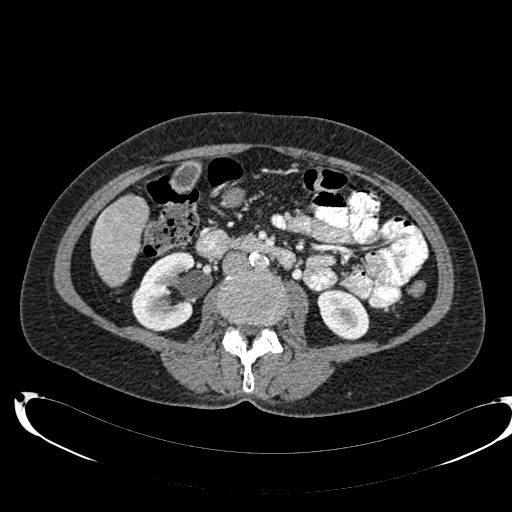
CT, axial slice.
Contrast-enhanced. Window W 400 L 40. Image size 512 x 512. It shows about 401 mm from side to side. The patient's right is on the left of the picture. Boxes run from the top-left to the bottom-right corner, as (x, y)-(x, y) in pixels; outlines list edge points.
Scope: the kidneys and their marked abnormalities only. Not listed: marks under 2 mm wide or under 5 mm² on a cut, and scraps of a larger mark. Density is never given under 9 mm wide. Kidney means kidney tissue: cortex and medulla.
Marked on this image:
Right kidney tissue: outline (179, 253) (187, 253) (193, 258) (193, 267) (191, 266) (188, 269) (184, 269) (163, 288) (160, 294) (161, 299) (167, 307) (171, 307) (178, 303) (186, 302) (191, 306) (192, 314) (183, 323) (172, 329) (149, 329) (134, 315) (133, 299) (135, 299) (136, 294) (149, 269) (165, 258) (174, 256) (175, 254), cut through its middle third. Left kidney tissue: outline (331, 290) (337, 290) (338, 292) (345, 292) (353, 296) (364, 307) (368, 316) (368, 328) (362, 336) (358, 338) (342, 337) (324, 322) (319, 306) (319, 299) (324, 292) (328, 292), cut through its lower third.
No focal abnormality is marked in either kidney on this image.